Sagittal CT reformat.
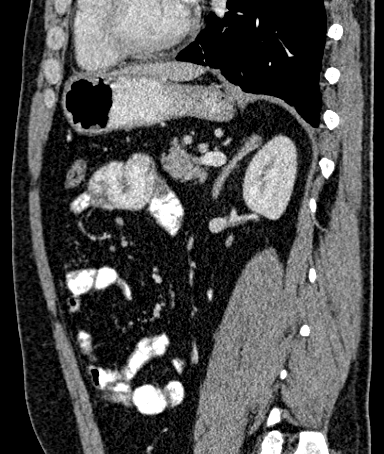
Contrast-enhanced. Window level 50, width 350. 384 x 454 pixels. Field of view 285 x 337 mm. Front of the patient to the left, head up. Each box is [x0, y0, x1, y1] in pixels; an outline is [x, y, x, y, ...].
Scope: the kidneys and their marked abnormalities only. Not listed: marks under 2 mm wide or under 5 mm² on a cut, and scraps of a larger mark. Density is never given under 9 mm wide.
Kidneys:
Left kidney tissue: outline [280, 135, 286, 136, 294, 145, 297, 170, 294, 179, 293, 189, 282, 214, 276, 219, 266, 219, 254, 212, 248, 206, 243, 195, 244, 178, 249, 165, 255, 155, 269, 141, 276, 136].
The left kidney shows no marked lesion here.